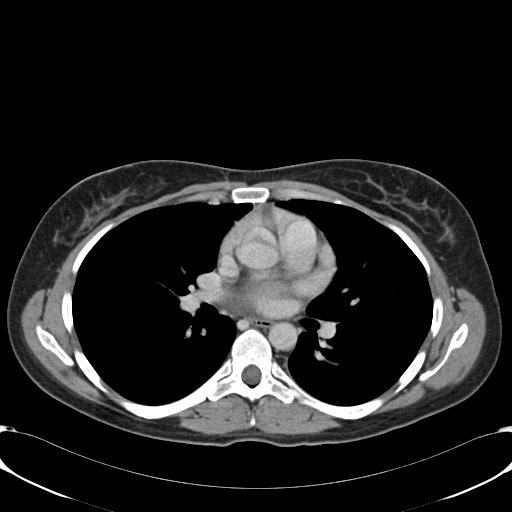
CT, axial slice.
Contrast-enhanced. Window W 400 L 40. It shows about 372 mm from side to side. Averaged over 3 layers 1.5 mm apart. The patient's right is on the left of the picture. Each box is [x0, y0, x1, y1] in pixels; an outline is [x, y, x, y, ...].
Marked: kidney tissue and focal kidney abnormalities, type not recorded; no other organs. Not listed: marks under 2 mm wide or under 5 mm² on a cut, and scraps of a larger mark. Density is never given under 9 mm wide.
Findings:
No kidney is on this slice, which lies about 10 cm above the level of the kidneys.